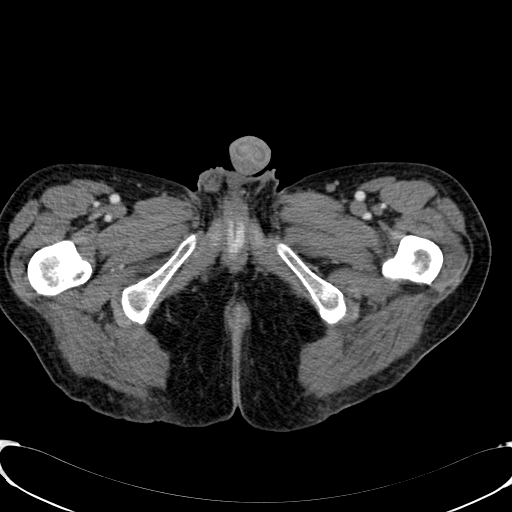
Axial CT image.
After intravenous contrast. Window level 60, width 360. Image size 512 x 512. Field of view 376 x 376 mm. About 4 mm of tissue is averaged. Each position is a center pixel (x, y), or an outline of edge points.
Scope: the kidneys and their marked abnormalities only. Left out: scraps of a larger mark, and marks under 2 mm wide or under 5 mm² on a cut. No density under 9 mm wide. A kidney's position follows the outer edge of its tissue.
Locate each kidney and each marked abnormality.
No kidney is on this slice, which lies about 22 cm below the level of the kidneys.